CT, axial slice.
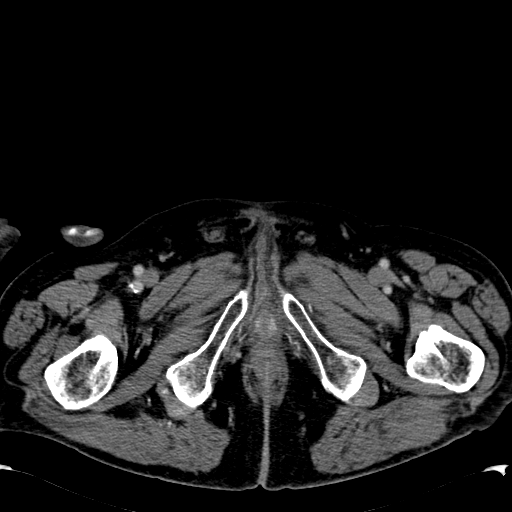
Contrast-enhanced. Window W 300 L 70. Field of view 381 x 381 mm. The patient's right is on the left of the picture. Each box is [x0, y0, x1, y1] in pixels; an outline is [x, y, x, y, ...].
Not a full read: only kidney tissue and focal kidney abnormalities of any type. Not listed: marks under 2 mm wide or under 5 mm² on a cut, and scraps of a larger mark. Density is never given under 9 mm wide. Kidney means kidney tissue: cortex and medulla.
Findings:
No kidney is on this slice, which lies roughly 24 cm below the level of the kidneys.